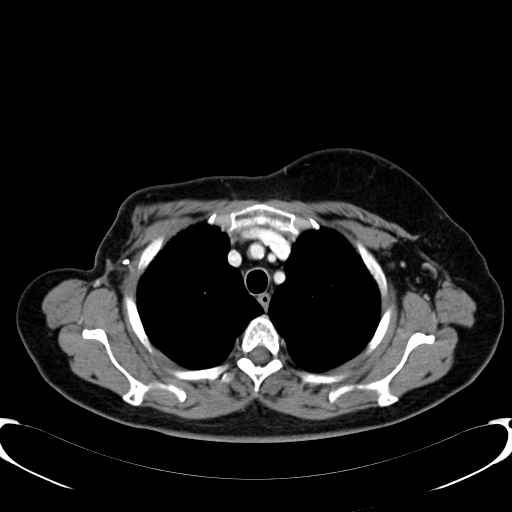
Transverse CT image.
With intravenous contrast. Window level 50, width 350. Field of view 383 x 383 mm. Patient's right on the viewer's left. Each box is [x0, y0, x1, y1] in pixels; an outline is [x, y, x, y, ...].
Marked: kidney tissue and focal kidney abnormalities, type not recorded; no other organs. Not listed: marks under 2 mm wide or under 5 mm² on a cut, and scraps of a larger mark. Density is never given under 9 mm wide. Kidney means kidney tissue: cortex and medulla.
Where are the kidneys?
No kidney is on this slice, which lies roughly 22 cm above the level of the kidneys.
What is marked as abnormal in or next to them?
None.